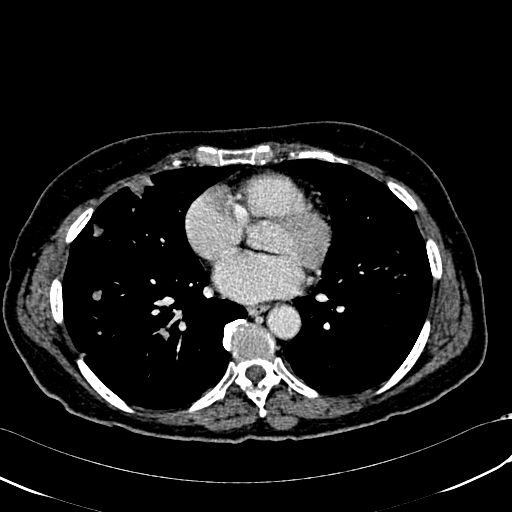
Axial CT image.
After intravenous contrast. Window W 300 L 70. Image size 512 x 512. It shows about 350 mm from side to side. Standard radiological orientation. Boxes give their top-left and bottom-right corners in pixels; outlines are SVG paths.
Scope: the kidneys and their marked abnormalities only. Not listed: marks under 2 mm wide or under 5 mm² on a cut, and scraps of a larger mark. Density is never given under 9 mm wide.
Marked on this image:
This slice is about 11 cm above the level of the kidneys and shows no kidney.